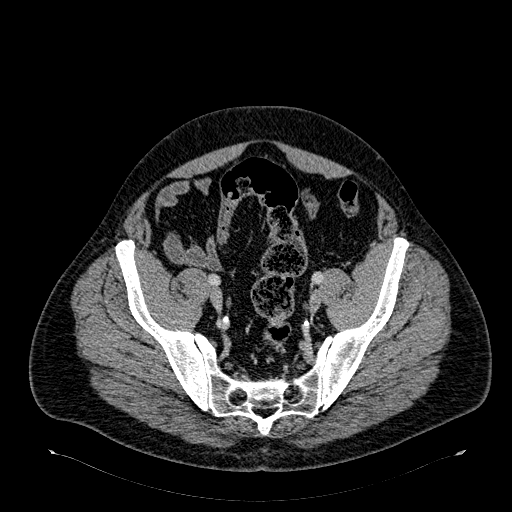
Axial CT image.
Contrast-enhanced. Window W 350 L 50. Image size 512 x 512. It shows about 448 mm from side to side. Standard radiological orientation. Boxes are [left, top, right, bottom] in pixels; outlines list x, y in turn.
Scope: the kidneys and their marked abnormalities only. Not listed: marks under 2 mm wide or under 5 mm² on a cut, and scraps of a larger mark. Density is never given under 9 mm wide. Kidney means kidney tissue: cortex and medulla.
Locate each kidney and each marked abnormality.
No kidney is on this slice, which lies roughly 13 cm below the level of the kidneys.